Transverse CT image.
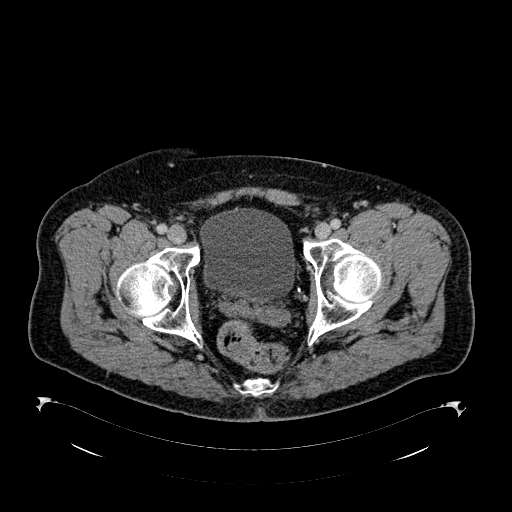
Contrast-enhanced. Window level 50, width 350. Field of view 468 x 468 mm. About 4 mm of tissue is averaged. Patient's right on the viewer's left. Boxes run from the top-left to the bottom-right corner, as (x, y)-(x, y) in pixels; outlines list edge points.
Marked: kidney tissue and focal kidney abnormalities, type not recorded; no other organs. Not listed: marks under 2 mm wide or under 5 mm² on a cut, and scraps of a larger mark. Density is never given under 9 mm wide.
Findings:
The slice lies below the level of the kidneys, by about 21 cm; no kidney tissue is cut.